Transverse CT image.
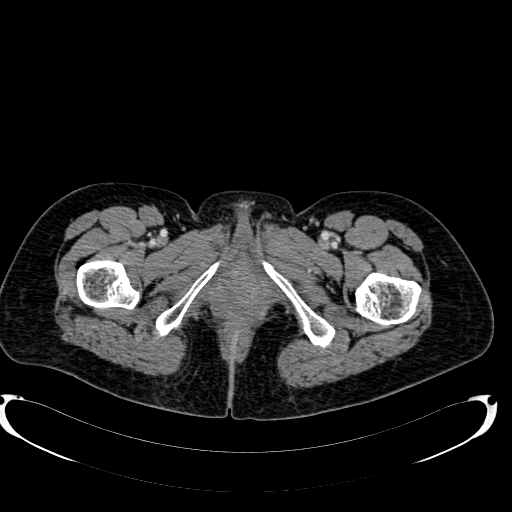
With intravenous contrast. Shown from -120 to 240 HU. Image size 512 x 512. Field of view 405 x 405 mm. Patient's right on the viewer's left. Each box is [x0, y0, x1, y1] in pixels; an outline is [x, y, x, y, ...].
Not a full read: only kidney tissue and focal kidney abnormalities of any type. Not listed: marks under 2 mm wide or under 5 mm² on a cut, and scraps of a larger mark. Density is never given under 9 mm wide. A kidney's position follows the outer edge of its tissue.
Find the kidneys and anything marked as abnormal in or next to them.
The slice lies below the level of the kidney, by about 23 cm; no kidney tissue is cut.